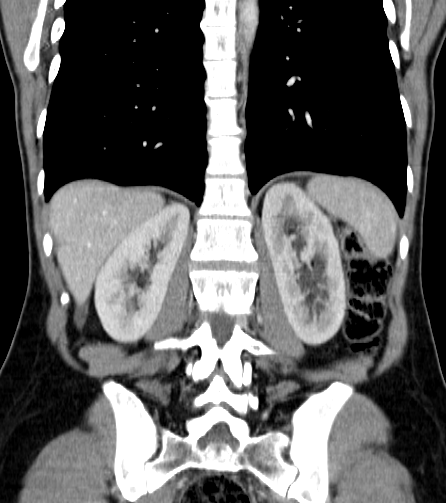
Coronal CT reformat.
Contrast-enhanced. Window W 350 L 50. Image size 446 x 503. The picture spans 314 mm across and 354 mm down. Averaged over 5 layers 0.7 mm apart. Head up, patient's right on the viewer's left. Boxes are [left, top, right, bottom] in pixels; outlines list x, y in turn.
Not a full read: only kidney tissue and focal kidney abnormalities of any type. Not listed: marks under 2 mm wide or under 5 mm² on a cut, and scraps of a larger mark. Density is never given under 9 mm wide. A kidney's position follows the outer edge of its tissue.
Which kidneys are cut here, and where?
Right kidney tissue: outline [173, 203, 185, 205, 189, 211, 189, 228, 185, 237, 183, 250, 179, 256, 175, 269, 170, 276, 168, 284, 165, 288, 164, 299, 162, 301, 162, 305, 158, 316, 151, 331, 145, 337, 137, 341, 131, 342, 116, 341, 106, 331, 96, 310, 95, 286, 98, 273, 109, 256, 128, 235, 131, 234, 144, 222, 154, 217, 156, 214, 165, 209, 168, 205]. Left kidney tissue: outline [287, 183, 302, 187, 309, 198, 331, 223, 340, 250, 341, 260, 344, 269, 347, 307, 345, 310, 343, 324, 334, 337, 319, 346, 311, 346, 301, 342, 288, 320, 286, 305, 281, 297, 276, 282, 275, 271, 263, 233, 262, 214, 264, 197, 272, 186].
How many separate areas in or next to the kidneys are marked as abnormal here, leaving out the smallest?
None.
No focal abnormality is marked in either kidney on this image.